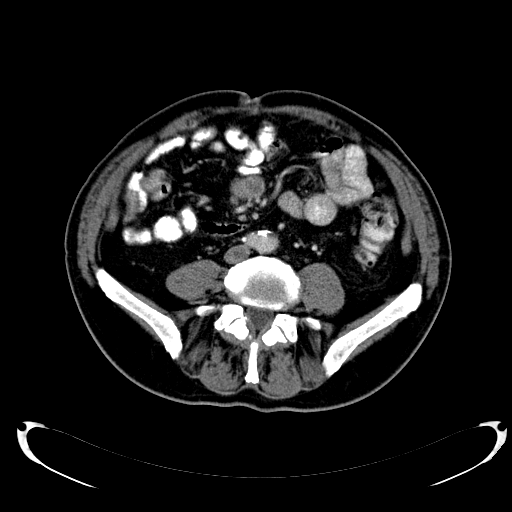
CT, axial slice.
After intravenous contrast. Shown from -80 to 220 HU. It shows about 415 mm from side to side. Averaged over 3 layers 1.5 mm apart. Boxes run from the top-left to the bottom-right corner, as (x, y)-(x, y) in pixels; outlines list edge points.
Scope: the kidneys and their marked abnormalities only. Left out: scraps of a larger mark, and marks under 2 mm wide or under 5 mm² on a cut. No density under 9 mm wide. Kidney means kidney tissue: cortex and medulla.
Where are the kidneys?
This slice is less than 3 cm below the level of the kidneys and shows no kidney.
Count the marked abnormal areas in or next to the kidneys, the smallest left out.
None.